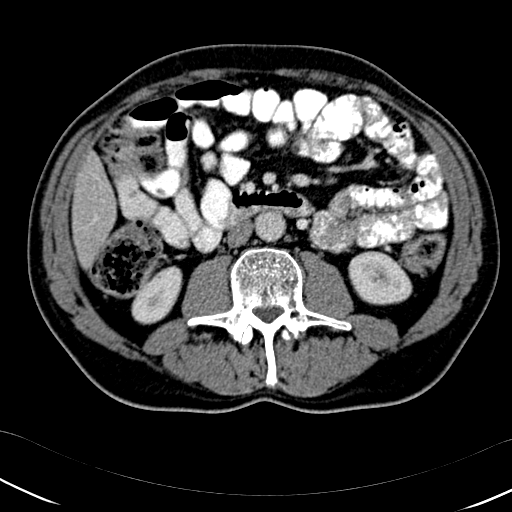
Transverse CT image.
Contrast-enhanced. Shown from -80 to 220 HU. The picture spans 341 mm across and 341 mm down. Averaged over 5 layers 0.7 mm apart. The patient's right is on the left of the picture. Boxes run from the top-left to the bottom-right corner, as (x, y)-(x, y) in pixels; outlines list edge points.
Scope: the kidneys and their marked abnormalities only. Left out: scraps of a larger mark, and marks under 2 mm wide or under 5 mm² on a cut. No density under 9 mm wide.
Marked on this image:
Right kidney tissue: outline (168, 267) (177, 267) (182, 272) (182, 285) (180, 286) (179, 294) (177, 295) (177, 299) (174, 303) (173, 308) (170, 310) (167, 317) (163, 318) (162, 320) (154, 321) (153, 323) (146, 324) (135, 320) (134, 315) (132, 314) (132, 305) (134, 304) (137, 291) (140, 290) (146, 282) (154, 278) (159, 272) (161, 272) (164, 269) (167, 269), cut through its lower pole. Left kidney tissue: outline (363, 252) (381, 252) (382, 254) (392, 258) (401, 266) (405, 274) (410, 278) (411, 284) (413, 285) (413, 290) (411, 291) (411, 294) (408, 297) (408, 299) (403, 300) (399, 303) (390, 303) (389, 305) (375, 305) (374, 303) (366, 302) (357, 294) (357, 292) (354, 290) (354, 286) (351, 284) (350, 273) (348, 272) (348, 267) (350, 266) (350, 261) (356, 255) (362, 254); the slice crosses its lower pole.
No lesion is recorded in either kidney on this cut.